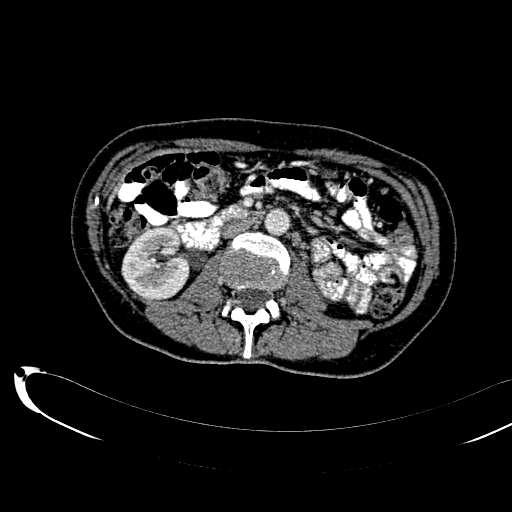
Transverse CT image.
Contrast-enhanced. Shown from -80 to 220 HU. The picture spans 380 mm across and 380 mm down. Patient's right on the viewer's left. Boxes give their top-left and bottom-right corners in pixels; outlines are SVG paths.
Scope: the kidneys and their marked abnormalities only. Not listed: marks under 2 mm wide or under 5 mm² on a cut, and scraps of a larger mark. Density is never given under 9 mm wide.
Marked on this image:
Right kidney tissue: outline M160 227H169L173 232H177L180 241V247L177 250H170L165 247H161L150 257L153 259H155L156 263L161 267L165 265L167 261L173 259L174 257H183L186 260L187 264L189 265V279L187 280L185 286L171 298L144 299L137 295L135 292H133L129 285L125 282L121 269L124 257L127 254L129 247L135 242L137 238L142 236L148 230Z. No left kidney on this image.
No focal abnormality is marked in the right kidney on this image.